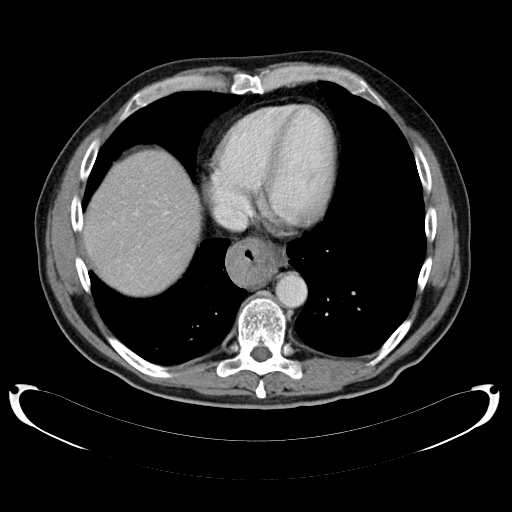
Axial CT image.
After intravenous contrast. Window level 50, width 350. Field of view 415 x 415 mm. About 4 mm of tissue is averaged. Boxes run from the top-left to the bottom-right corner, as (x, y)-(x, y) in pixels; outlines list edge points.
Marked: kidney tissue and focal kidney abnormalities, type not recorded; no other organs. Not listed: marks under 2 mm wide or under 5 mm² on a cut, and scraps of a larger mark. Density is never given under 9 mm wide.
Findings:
No kidney is on this slice, which lies about 8 cm above the level of the kidneys.